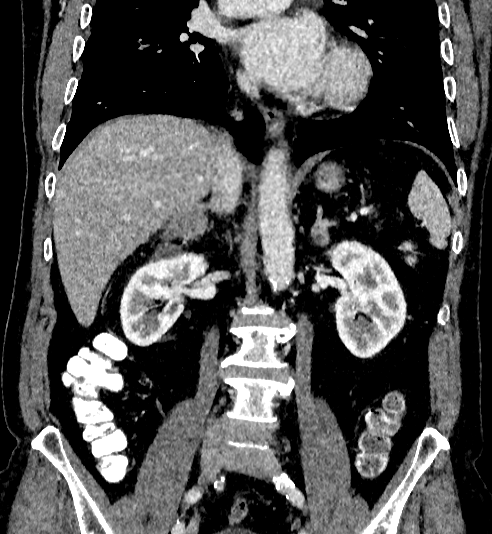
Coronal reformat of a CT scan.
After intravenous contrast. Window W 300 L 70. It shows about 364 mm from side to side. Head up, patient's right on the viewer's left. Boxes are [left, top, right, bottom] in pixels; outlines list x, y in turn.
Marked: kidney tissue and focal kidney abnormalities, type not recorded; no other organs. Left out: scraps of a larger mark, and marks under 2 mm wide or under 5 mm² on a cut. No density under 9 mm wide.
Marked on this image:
Right kidney tissue: outline [181, 255, 195, 255, 203, 259, 205, 261, 204, 274, 182, 289, 167, 291, 167, 293, 171, 293, 173, 296, 163, 296, 160, 299, 156, 300, 150, 306, 147, 313, 150, 315, 158, 314, 165, 308, 165, 306, 171, 298, 178, 299, 184, 305, 184, 311, 181, 316, 177, 319, 174, 325, 165, 334, 165, 336, 157, 343, 149, 347, 139, 347, 131, 343, 124, 334, 122, 318, 120, 316, 120, 305, 122, 303, 124, 289, 129, 280, 135, 272, 146, 264, 152, 264, 162, 259]. Left kidney [329, 239, 409, 361].
Smaller part of the mass next to the right kidney, 25 x 12 mm, outline [164, 242, 167, 242, 171, 245, 177, 246, 183, 254, 180, 254, 175, 257, 170, 257, 159, 261, 150, 262, 154, 256, 155, 251, 157, 248]; attenuation near 30 HU, hypodense to the adjacent parenchyma (185 HU).
36 x 28 mm mass next to the right kidney, outline [187, 203, 204, 204, 202, 212, 209, 218, 209, 228, 203, 234, 193, 239, 185, 239, 181, 237, 168, 237, 165, 231, 165, 226, 170, 218, 170, 212]; probably arising from the adrenal gland; mean about 70 HU.
7 x 5 mm lesion of the left kidney, lower pole, at [357, 340, 368, 348].